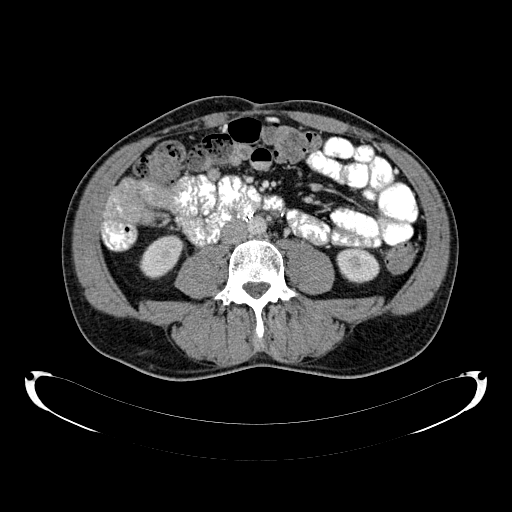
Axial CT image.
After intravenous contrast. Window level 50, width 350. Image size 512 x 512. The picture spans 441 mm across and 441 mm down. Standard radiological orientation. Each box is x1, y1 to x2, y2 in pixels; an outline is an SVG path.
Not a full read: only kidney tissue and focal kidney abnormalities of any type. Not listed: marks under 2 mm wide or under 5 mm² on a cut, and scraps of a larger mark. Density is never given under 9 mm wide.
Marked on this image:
Right kidney tissue: x1=138 y1=234 x2=185 y2=281, at the level of its lower pole. Left kidney x1=336 y1=248 x2=382 y2=285, at the level of its lower pole.
No abnormality is recorded in either kidney on this cut.